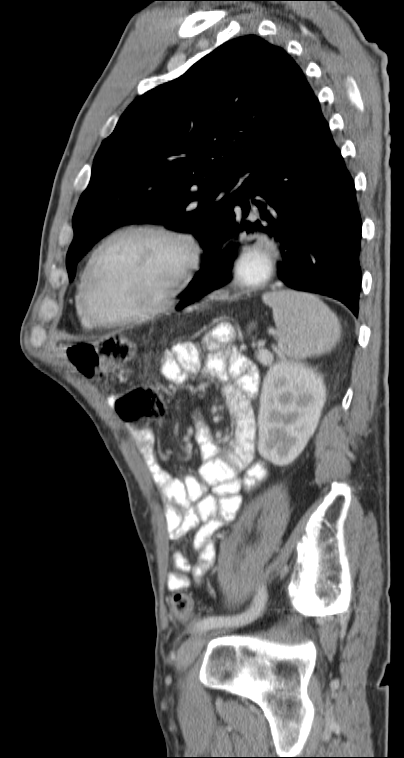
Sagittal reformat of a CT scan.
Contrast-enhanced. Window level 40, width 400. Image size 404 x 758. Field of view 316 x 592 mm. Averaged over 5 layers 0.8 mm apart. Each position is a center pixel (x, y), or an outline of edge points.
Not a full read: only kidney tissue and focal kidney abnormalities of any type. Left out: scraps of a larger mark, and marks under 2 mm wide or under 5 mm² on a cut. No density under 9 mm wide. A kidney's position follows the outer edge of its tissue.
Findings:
Left kidney tissue: outline (280, 361) (297, 362) (301, 365) (309, 367) (311, 370) (316, 371) (323, 378) (327, 393) (325, 406) (323, 408) (317, 428) (312, 437) (302, 453) (296, 458) (293, 463) (284, 468) (277, 467) (271, 464) (269, 461) (265, 460) (258, 450) (258, 412) (262, 392) (262, 384) (264, 378) (271, 367).
No abnormality is recorded in the left kidney on this cut.